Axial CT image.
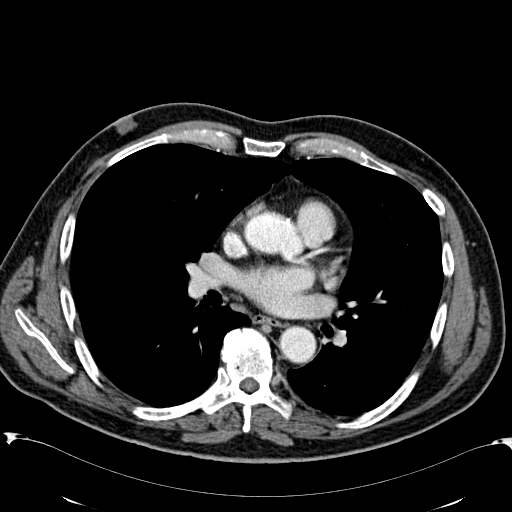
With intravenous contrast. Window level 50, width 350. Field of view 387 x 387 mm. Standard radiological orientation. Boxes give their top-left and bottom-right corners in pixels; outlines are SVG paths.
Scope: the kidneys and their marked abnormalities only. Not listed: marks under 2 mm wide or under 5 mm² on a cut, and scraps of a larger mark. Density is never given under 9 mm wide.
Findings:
This slice is roughly 12 cm above the level of the kidneys and shows no kidney.